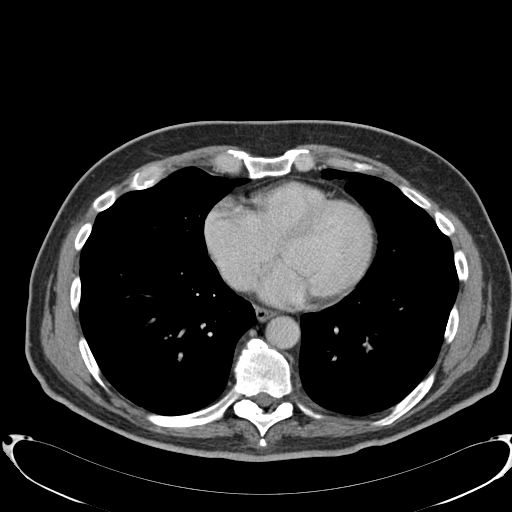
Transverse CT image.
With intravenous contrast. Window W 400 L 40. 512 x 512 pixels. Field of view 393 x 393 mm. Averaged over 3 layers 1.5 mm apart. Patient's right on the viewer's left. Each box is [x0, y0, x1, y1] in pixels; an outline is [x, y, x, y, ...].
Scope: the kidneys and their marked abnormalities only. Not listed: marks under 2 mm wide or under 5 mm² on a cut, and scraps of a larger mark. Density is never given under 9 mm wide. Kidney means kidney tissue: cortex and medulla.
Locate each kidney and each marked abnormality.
The slice lies above the level of the kidneys, by roughly 11 cm; no kidney tissue is cut.